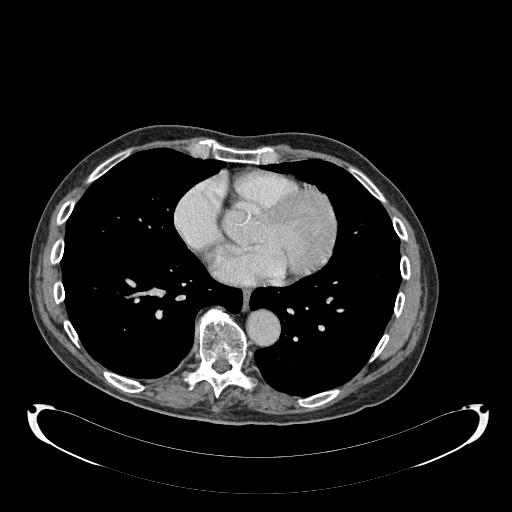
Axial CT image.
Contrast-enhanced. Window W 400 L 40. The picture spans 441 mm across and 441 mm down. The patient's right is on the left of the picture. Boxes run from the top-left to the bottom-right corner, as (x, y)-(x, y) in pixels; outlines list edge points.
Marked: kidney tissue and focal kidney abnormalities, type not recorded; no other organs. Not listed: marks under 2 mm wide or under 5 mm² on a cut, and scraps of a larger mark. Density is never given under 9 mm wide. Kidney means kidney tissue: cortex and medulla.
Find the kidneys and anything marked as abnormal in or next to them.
No kidney is on this slice, which lies about 8 cm above the level of the kidneys.